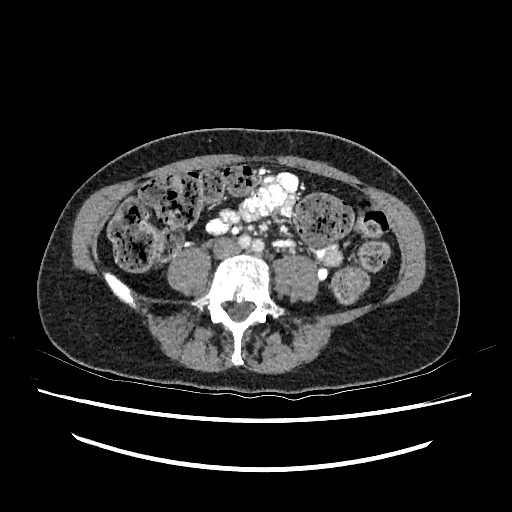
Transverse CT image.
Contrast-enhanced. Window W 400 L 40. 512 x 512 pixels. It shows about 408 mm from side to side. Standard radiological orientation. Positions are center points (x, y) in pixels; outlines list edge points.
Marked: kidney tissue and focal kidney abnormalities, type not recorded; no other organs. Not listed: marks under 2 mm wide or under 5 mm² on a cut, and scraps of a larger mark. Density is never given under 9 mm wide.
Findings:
This slice is about 3 cm below the level of the kidneys and shows no kidney.